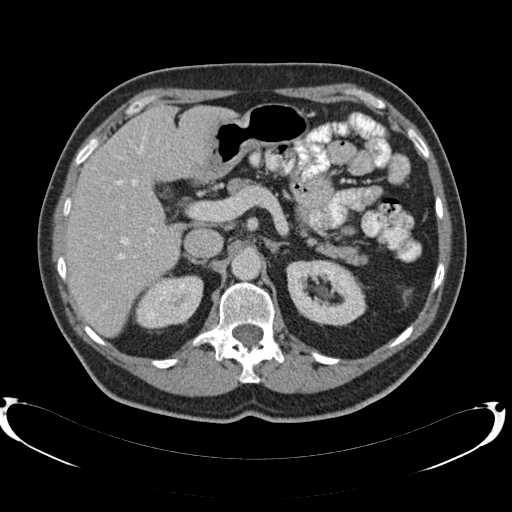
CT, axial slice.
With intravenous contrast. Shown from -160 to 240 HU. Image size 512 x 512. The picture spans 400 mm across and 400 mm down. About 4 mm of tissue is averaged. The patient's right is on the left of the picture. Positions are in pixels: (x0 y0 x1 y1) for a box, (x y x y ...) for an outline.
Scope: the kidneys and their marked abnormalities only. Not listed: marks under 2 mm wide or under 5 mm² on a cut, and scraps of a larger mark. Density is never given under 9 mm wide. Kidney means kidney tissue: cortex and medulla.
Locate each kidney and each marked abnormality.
Right kidney tissue: (135 276 205 329), at the level of its upper pole. Left kidney (285 259 366 327).
No focal abnormality is recorded in either kidney on this cut.